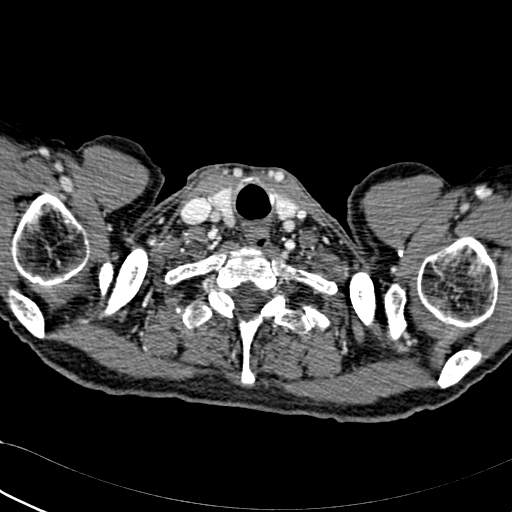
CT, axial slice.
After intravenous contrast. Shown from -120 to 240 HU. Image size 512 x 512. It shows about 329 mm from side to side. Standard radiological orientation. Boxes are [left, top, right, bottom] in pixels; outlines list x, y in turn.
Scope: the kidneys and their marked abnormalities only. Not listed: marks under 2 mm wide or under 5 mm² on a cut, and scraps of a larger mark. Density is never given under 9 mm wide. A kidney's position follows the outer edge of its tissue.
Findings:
The slice lies above the level of the kidney, by roughly 28 cm; no kidney tissue is cut.